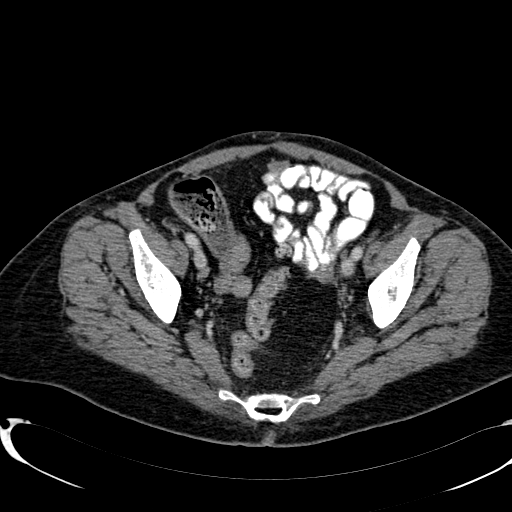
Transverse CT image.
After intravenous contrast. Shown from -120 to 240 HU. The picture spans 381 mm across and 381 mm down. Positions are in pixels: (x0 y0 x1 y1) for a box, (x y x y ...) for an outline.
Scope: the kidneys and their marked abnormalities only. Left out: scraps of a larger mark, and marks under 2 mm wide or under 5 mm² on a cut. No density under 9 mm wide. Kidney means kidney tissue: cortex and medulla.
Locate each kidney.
The slice lies below the level of the kidneys, by roughly 11 cm; no kidney tissue is cut.
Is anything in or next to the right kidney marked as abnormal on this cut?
No.
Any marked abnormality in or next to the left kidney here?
No.